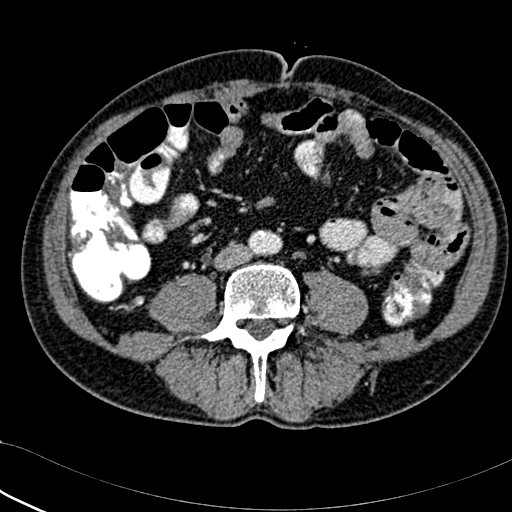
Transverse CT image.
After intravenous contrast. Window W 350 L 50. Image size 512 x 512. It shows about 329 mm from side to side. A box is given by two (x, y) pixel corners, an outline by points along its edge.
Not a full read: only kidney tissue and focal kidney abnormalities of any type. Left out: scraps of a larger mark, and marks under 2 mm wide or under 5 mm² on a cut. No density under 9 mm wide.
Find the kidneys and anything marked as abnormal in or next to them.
The slice lies below the level of the kidney, by less than 3 cm; no kidney tissue is cut.